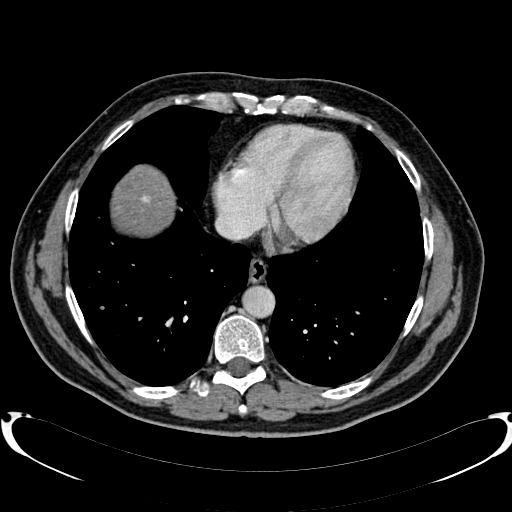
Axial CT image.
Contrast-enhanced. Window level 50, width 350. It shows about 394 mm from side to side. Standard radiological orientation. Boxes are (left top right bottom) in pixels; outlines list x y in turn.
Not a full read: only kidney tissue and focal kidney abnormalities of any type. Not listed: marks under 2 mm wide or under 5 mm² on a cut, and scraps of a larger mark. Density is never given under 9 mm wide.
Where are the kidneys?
No kidney is on this slice, which lies roughly 8 cm above the level of the kidneys.
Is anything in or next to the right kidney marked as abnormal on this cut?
No.
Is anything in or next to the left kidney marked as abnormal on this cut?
No.